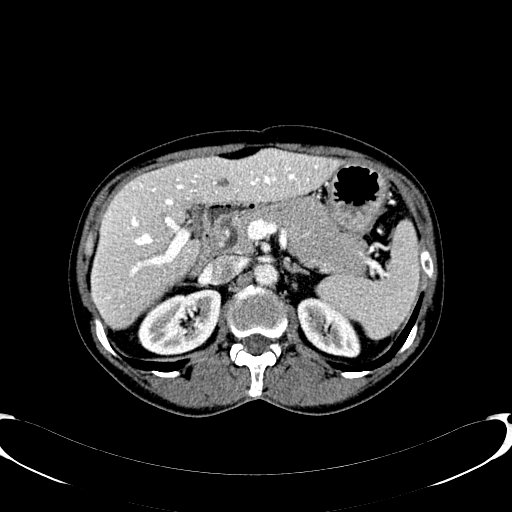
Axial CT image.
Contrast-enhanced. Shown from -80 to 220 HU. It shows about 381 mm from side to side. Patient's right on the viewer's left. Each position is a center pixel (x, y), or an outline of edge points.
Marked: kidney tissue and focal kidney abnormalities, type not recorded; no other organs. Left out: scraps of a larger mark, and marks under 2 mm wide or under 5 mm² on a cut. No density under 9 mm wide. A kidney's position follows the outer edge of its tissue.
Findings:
Right kidney tissue: outline (204, 290) (218, 291) (221, 297) (221, 304) (218, 323) (216, 324) (214, 331) (212, 332) (210, 337) (202, 345) (193, 349) (192, 351) (186, 351) (176, 355) (160, 355) (149, 351) (141, 344) (141, 325) (144, 322) (145, 317) (156, 306) (167, 301) (169, 298) (176, 296) (189, 296) (189, 294) (193, 294). Left kidney tissue: outline (305, 300) (323, 301) (331, 306) (337, 313) (347, 318) (349, 323) (352, 325) (357, 338) (359, 339) (359, 355) (354, 357) (333, 355) (332, 353) (325, 352) (322, 349) (317, 348) (306, 337) (304, 332) (302, 331) (298, 316) (298, 305), at the level of its upper third.
No abnormality is recorded in either kidney on this cut.